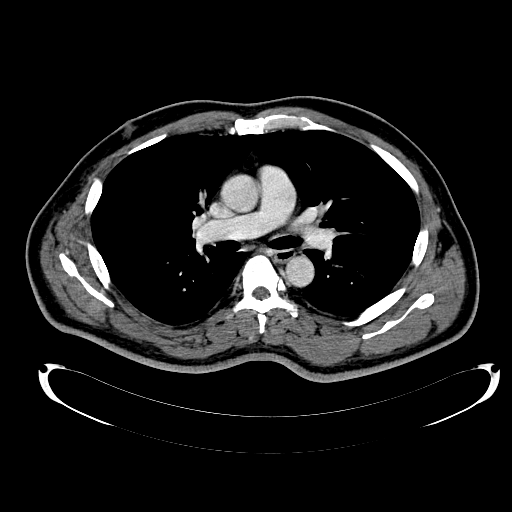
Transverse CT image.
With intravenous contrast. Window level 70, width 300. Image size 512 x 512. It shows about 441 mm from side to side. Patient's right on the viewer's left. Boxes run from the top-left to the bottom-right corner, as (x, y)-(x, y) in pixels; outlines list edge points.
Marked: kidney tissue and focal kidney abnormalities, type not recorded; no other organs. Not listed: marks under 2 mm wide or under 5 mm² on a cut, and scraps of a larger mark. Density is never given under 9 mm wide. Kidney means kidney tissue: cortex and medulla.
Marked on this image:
No kidney is on this slice, which lies about 14 cm above the level of the kidneys.